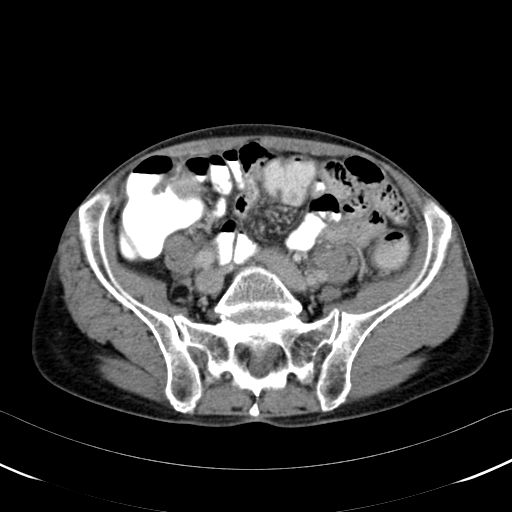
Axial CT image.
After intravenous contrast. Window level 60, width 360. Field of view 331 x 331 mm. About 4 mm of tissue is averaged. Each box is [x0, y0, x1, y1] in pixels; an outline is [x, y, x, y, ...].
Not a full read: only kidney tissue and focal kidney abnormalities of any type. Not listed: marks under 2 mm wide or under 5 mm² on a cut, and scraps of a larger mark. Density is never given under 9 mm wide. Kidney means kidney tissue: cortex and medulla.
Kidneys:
No kidney is on this slice, which lies less than 3 cm below the level of the kidneys.